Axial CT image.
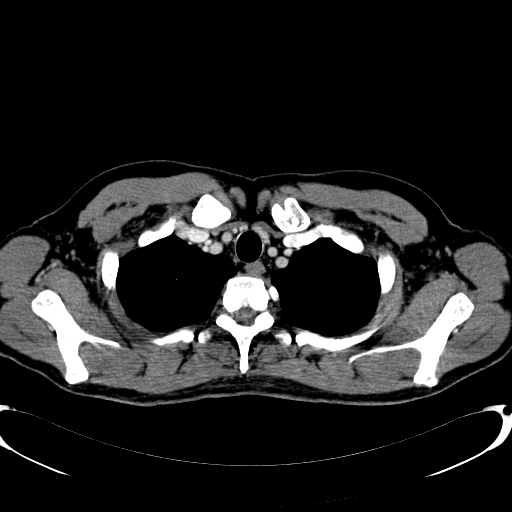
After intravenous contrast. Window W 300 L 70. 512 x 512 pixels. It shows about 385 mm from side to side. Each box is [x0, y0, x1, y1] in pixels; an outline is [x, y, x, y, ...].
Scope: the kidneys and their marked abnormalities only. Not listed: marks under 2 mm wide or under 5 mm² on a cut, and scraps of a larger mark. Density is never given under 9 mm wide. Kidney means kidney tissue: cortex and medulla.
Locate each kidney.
The slice lies above the level of the kidneys, by roughly 29 cm; no kidney tissue is cut.
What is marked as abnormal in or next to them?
None.